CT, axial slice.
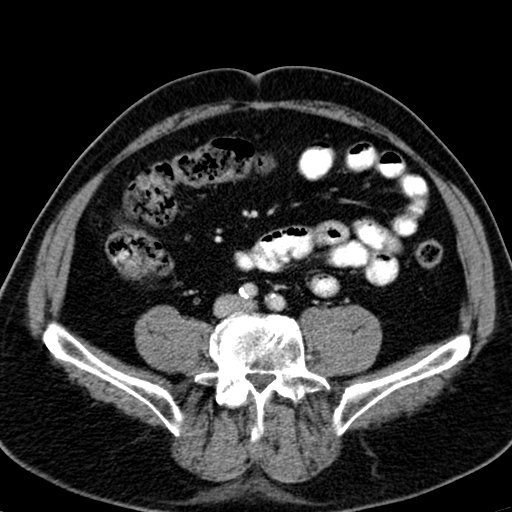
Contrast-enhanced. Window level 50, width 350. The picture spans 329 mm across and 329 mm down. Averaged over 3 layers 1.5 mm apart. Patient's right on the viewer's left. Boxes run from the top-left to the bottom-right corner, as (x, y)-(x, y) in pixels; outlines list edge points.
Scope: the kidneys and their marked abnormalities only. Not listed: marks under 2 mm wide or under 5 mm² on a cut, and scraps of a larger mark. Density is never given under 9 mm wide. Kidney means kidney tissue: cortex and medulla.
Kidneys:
This slice is about 3 cm below the level of the kidneys and shows no kidney.